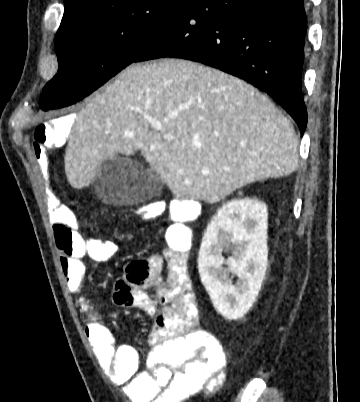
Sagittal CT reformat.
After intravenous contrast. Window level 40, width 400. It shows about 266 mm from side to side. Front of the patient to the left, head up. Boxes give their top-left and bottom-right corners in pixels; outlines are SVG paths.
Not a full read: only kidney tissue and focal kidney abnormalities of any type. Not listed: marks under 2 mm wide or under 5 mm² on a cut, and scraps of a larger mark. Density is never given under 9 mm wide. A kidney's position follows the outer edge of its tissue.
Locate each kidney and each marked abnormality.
Right kidney x1=195 y1=197 x2=270 y2=321.
The right kidney shows no marked lesion here.